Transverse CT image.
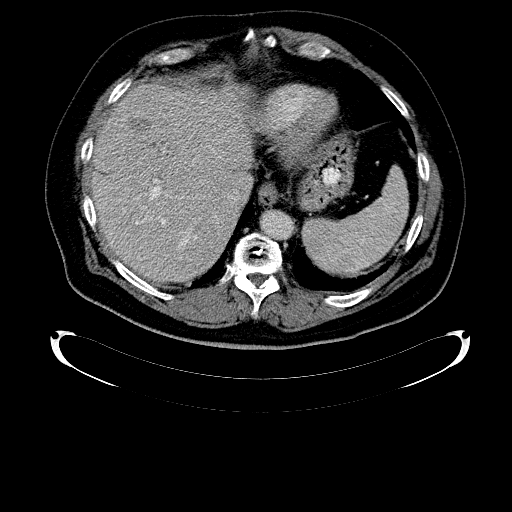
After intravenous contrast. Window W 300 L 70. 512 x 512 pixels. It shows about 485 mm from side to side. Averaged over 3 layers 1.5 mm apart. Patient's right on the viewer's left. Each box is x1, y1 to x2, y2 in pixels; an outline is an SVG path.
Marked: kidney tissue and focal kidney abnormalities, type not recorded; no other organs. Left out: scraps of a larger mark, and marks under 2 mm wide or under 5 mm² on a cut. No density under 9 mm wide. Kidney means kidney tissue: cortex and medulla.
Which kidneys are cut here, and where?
The slice lies above the level of the kidneys, by roughly 5 cm; no kidney tissue is cut.
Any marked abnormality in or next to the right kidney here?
No.
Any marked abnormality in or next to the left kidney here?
No.